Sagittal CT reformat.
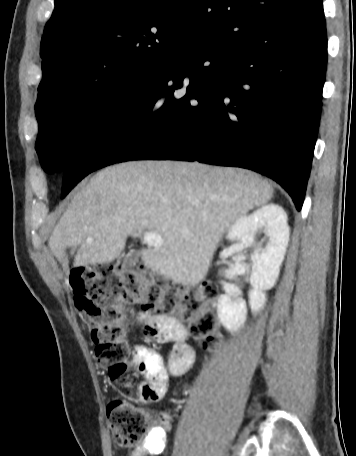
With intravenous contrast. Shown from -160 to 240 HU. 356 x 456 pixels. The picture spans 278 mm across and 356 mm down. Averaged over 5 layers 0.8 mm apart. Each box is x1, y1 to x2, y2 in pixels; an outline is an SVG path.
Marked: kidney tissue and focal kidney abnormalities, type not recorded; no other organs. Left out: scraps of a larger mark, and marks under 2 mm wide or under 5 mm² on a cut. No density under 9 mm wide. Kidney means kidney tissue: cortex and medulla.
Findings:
Right kidney tissue: in two parts, outline M226 294L241 295L245 303V321L237 331H230L227 329L222 323L218 315V298L222 295Z and outline M266 205H277L286 212L288 217V227L290 233L287 249L284 254L276 283L266 291V303L261 308L254 310L248 302L251 268L254 263L261 257L266 249L268 243V240L266 237L267 234L264 230H257L253 235L254 240L249 243H242L230 239L228 234L231 229L243 217L253 210Z.
No lesion is recorded in the right kidney on this cut.